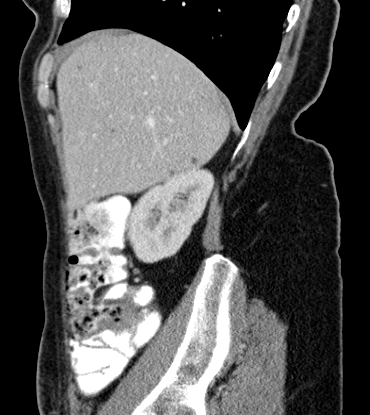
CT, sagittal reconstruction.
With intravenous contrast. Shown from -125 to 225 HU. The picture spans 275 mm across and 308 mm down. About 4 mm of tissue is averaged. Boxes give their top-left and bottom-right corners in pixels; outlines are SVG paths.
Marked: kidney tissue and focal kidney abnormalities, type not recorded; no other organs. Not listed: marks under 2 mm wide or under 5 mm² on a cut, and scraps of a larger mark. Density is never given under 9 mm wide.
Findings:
Right kidney tissue: outline M193 169L208 170L212 174L214 181L211 195L209 197L207 206L203 214L193 225L188 238L183 243L176 254L154 263H144L139 260L135 254L129 238L131 220L130 218L132 209L139 198L151 188L160 185L177 174Z.
No focal lesion is recorded in the right kidney on this cut.